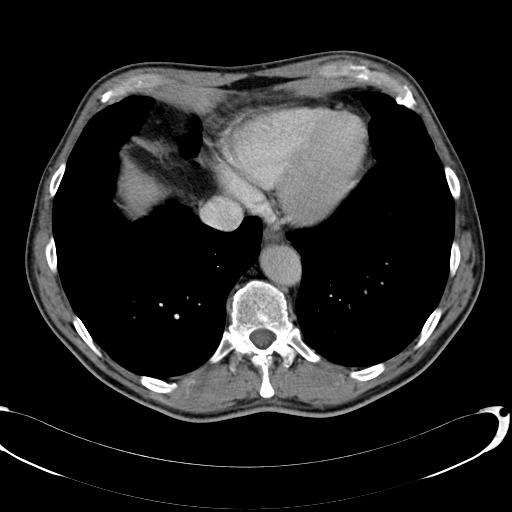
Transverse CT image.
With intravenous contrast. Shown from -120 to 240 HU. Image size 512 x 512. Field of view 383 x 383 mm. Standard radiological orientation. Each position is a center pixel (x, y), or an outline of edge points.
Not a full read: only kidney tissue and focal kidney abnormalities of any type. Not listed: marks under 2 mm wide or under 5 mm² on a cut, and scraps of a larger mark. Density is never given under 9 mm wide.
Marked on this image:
No kidney is on this slice, which lies about 6 cm above the level of the kidneys.